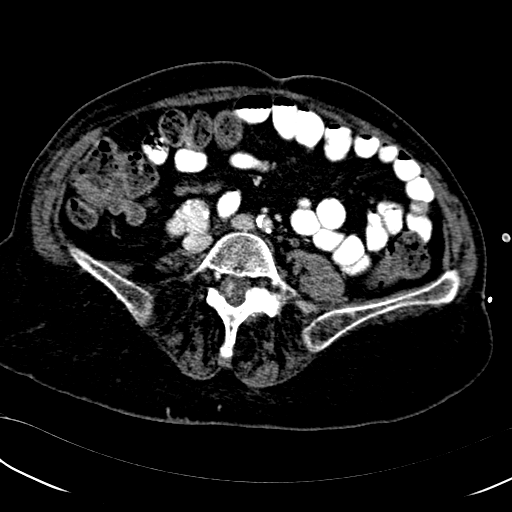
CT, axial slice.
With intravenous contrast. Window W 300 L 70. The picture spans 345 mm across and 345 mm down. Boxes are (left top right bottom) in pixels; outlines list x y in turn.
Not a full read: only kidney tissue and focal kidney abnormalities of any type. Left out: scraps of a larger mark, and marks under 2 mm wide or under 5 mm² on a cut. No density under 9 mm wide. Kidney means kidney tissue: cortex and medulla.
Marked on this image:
This slice is about 5 cm below the level of the kidney and shows no kidney.